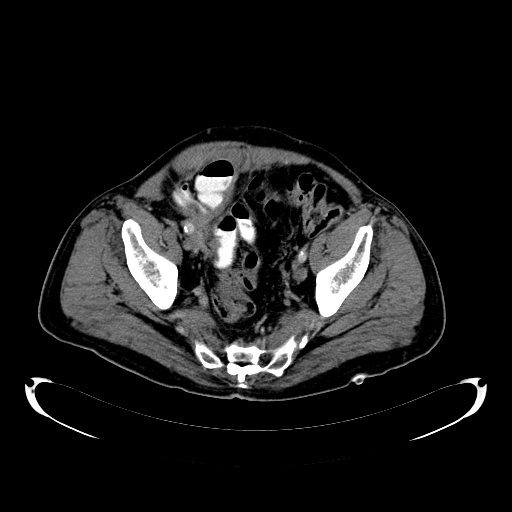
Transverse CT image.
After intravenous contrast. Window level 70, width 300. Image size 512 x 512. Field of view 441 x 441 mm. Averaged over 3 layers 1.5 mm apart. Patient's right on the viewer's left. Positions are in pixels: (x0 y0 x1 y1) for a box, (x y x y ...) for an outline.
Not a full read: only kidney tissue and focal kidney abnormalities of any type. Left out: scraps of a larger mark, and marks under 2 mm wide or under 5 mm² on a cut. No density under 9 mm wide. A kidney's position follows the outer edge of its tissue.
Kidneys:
The slice lies below the level of the kidneys, by about 7 cm; no kidney tissue is cut.